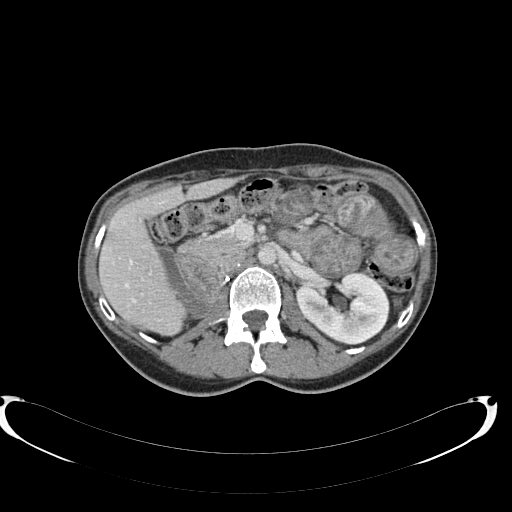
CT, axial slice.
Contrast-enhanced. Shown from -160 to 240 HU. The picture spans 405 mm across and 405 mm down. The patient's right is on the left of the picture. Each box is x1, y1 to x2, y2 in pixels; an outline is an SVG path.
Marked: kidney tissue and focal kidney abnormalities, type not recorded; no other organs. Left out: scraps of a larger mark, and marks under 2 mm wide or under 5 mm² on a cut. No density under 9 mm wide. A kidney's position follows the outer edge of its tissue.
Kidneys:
The right renal fossa holds no kidney. Left kidney tissue: x1=295 y1=272 x2=390 y2=346, at the level of its mid portion.
No focal abnormality is recorded in the left kidney on this cut.